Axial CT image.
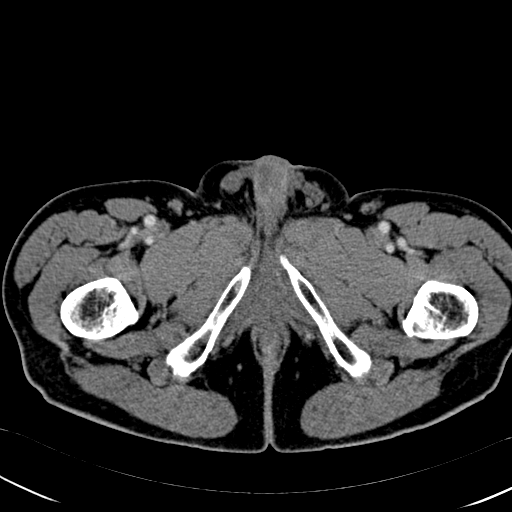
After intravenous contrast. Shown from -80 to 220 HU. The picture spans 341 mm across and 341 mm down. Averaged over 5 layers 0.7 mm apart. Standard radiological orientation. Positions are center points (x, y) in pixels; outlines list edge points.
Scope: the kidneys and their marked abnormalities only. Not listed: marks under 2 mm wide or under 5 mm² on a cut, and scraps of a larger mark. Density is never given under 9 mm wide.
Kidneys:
No kidney is on this slice, which lies about 24 cm below the level of the kidneys.